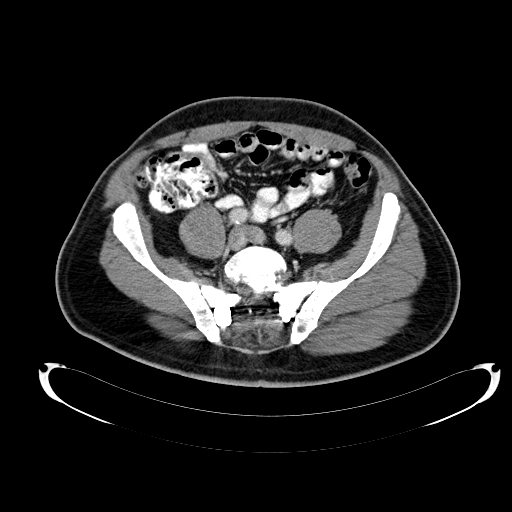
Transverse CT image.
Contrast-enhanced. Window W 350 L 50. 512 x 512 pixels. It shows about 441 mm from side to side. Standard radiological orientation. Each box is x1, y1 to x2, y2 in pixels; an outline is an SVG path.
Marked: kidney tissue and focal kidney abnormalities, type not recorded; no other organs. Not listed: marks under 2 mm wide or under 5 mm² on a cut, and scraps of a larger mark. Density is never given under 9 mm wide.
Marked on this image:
The slice lies below the level of the kidneys, by roughly 7 cm; no kidney tissue is cut.